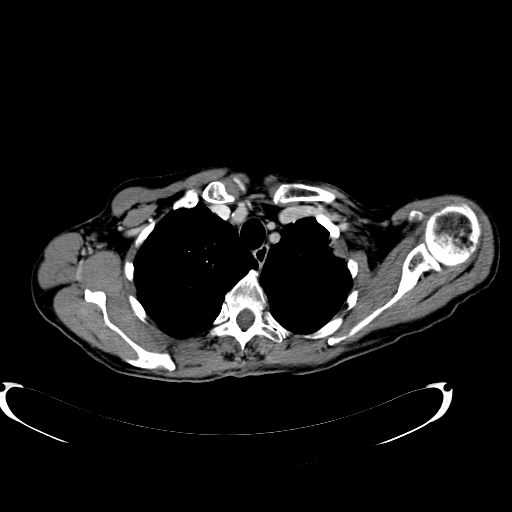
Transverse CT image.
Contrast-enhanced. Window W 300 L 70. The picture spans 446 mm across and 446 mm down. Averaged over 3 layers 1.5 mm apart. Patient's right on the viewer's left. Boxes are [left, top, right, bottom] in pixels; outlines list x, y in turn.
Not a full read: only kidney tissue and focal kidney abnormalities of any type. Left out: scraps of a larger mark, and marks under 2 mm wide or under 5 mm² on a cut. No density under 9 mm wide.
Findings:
The slice lies above the level of the kidneys, by about 25 cm; no kidney tissue is cut.